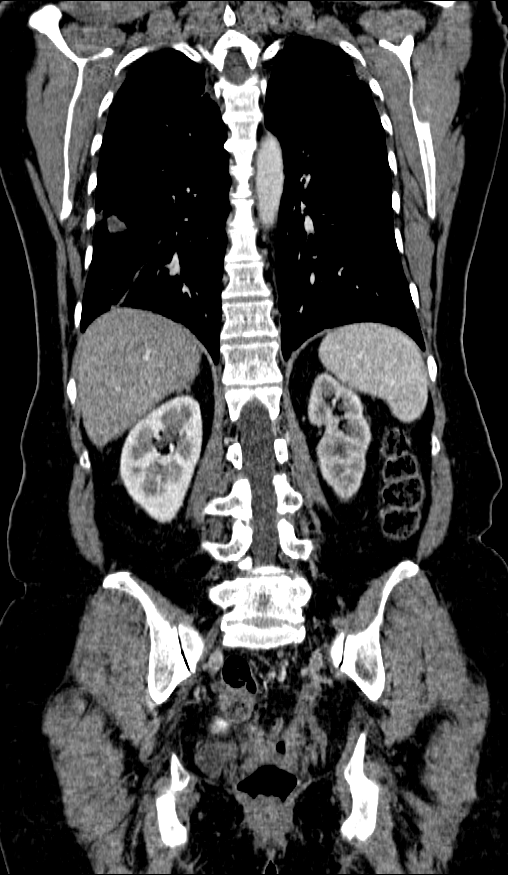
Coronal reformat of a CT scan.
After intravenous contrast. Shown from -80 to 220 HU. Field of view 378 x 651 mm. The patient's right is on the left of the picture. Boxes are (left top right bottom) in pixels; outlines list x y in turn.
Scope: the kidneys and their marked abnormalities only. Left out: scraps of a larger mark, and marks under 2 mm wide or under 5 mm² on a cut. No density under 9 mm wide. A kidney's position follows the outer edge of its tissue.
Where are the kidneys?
Right kidney tissue: outline (186 393 189 393 200 405 200 412 202 414 203 423 202 449 200 451 200 456 196 463 194 473 192 475 190 485 185 495 183 505 179 512 177 513 176 517 172 522 157 522 140 506 136 504 121 480 121 475 119 473 121 454 124 448 126 438 133 427 139 421 141 421 161 405). Left kidney tissue: outline (320 373 328 373 335 377 342 385 350 389 353 393 357 395 362 402 364 416 367 418 370 424 371 441 366 455 366 469 364 471 362 483 357 493 347 502 344 502 336 496 331 487 327 484 321 475 319 459 317 457 317 446 324 432 324 430 321 427 312 425 308 417 310 390 312 388 314 379).
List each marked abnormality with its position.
No focal abnormality is marked in either kidney on this image.